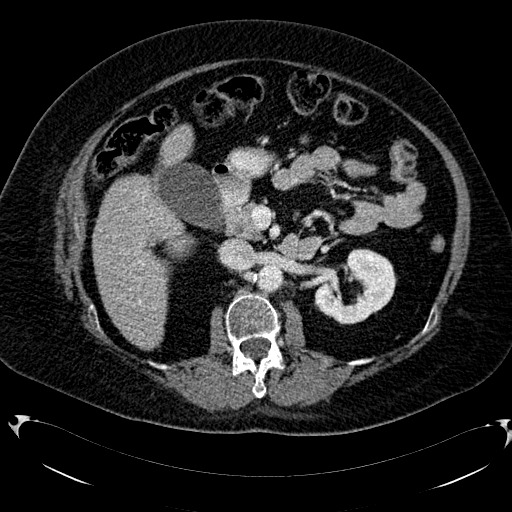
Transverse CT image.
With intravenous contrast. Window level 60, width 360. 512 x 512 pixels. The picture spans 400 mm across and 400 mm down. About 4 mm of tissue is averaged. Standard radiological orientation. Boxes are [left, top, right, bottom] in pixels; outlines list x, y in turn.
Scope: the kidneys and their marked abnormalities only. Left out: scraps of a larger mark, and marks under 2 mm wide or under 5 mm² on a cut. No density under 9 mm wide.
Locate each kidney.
This cut lies at the very end of the right kidney. Left kidney tissue: outline [356, 250, 369, 250, 385, 257, 393, 266, 396, 285, 394, 286, 393, 296, 387, 305, 381, 308, 379, 311, 372, 314, 365, 320, 353, 324, 343, 324, 339, 323, 333, 317, 326, 315, 320, 310, 321, 308, 319, 307, 315, 305, 315, 294, 317, 289, 322, 287, 324, 284, 330, 283, 332, 284, 334, 295, 336, 297, 339, 297, 344, 305, 347, 306, 355, 304, 358, 297, 360, 297, 364, 293, 365, 288, 364, 284, 357, 278, 348, 265, 349, 253].
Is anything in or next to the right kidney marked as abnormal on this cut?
No.
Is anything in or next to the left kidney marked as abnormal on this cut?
None to list on this cut.